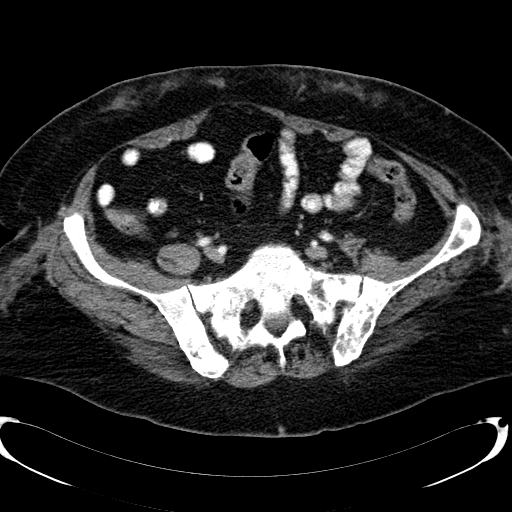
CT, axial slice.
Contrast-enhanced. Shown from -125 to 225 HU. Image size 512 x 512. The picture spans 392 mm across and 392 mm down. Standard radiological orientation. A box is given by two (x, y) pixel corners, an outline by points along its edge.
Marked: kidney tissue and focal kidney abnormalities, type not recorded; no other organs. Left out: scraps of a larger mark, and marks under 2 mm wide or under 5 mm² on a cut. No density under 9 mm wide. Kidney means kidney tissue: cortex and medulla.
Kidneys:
The slice lies below the level of the kidneys, by about 9 cm; no kidney tissue is cut.